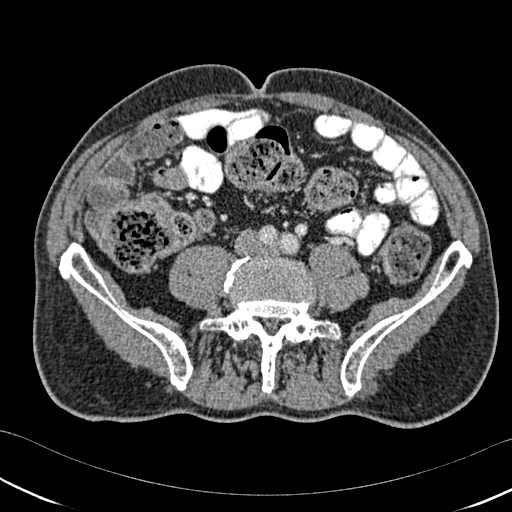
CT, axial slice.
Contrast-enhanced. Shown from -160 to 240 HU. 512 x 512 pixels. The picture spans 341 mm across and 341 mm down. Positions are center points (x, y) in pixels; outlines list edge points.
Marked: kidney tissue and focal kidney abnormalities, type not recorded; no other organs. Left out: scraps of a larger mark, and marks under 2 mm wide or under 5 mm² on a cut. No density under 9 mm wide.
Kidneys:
No kidney is on this slice, which lies roughly 5 cm below the level of the kidneys.